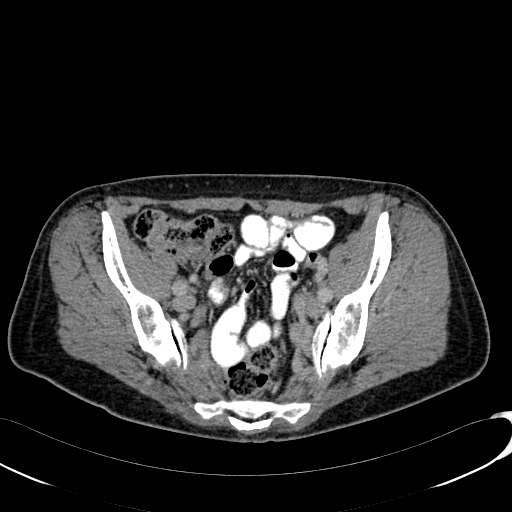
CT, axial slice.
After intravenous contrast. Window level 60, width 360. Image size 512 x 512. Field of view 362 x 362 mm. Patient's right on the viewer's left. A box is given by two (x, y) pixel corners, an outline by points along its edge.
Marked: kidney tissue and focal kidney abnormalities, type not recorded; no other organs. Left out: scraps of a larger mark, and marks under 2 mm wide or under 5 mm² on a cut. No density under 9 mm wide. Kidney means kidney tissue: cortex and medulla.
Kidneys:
This slice is about 12 cm below the level of the kidneys and shows no kidney.